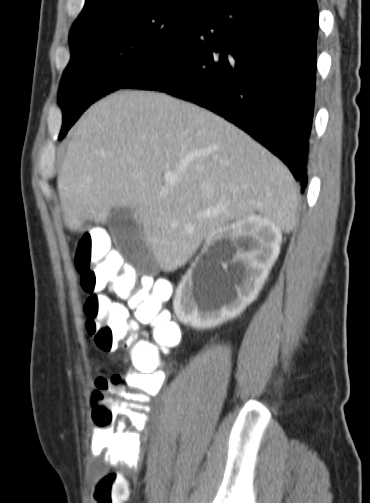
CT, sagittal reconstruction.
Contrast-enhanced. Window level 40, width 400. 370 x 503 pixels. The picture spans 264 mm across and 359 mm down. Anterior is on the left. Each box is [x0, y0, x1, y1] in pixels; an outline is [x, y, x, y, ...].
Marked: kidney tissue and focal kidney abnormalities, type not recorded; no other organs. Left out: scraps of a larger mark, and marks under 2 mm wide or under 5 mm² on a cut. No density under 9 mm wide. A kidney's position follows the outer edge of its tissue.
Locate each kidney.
Right kidney [171, 213, 284, 332].
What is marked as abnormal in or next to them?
No focal lesion is recorded in the right kidney on this cut.